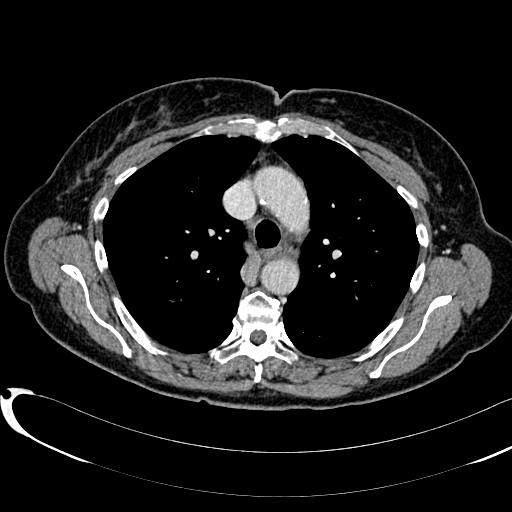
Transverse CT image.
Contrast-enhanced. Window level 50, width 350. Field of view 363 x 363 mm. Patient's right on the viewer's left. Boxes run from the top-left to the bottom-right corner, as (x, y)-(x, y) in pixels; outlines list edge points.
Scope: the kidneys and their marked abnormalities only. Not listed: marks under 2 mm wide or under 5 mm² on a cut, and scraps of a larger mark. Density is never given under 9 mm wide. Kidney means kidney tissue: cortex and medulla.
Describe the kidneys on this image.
This slice is about 18 cm above the level of the kidneys and shows no kidney.